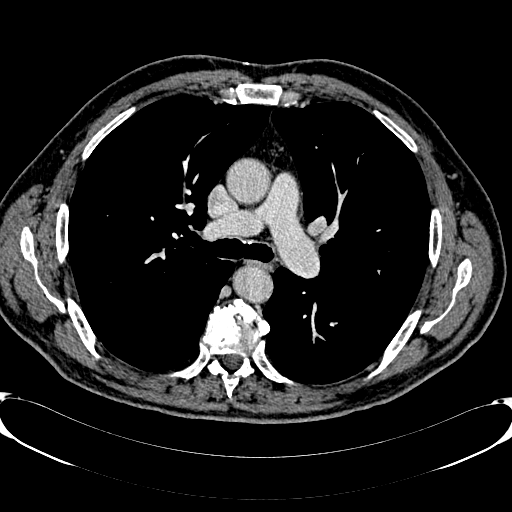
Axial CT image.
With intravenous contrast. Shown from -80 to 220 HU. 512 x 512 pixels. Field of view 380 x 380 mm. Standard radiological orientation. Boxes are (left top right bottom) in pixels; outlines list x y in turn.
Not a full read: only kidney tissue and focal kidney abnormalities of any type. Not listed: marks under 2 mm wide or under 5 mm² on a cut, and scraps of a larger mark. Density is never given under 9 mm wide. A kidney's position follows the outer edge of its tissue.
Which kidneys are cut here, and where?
No kidney is on this slice, which lies roughly 16 cm above the level of the kidneys.
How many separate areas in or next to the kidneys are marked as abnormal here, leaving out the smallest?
None.